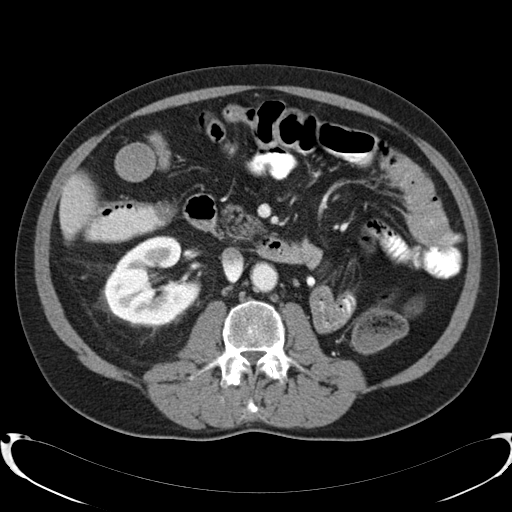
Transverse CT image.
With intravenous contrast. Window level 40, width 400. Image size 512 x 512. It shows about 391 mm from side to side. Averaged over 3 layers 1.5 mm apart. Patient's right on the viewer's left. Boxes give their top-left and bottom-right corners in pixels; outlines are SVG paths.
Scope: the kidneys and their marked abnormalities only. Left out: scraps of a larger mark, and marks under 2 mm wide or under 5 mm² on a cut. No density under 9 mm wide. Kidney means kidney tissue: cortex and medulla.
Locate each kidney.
Right kidney x1=103 y1=235 x2=202 y2=328, at the level of its interpolar region. There is no left kidney.
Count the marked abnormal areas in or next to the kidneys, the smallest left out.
None.
The right kidney shows no marked abnormality here.